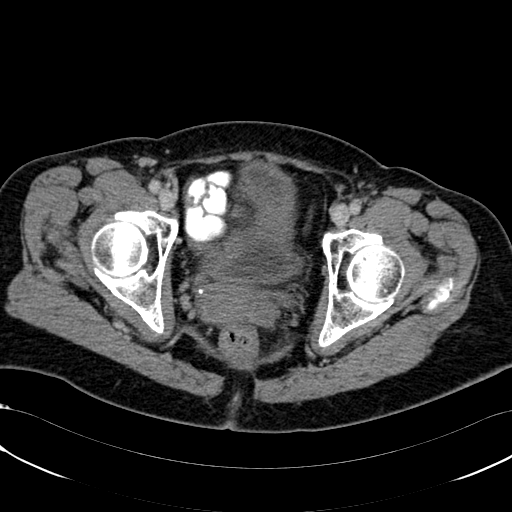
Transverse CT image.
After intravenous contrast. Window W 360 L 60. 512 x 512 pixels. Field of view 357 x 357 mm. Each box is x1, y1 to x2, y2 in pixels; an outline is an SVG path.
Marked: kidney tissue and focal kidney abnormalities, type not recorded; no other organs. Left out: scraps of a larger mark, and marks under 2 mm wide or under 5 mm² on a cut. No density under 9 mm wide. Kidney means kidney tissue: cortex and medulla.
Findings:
No kidney is on this slice, which lies roughly 12 cm below the level of the kidneys.